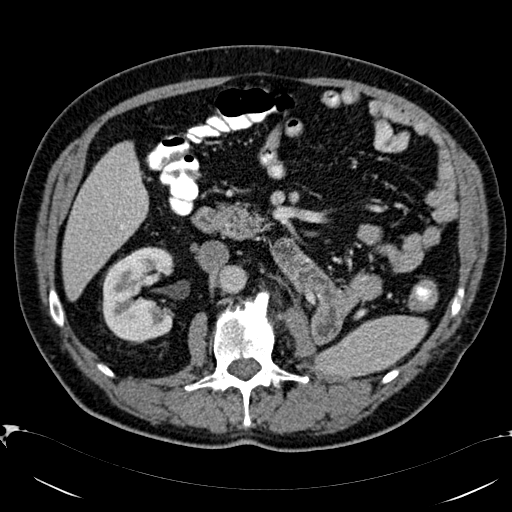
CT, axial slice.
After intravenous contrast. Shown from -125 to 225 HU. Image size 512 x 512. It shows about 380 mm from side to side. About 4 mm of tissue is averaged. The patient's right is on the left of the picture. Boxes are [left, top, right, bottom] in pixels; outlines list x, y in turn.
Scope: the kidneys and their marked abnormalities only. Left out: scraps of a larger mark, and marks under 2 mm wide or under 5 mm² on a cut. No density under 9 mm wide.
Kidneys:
The right renal parenchyma is at [101, 246, 176, 343]; the slice crosses its mid portion. The left renal fossa holds no kidney.
No focal abnormality is marked in the right kidney on this image.